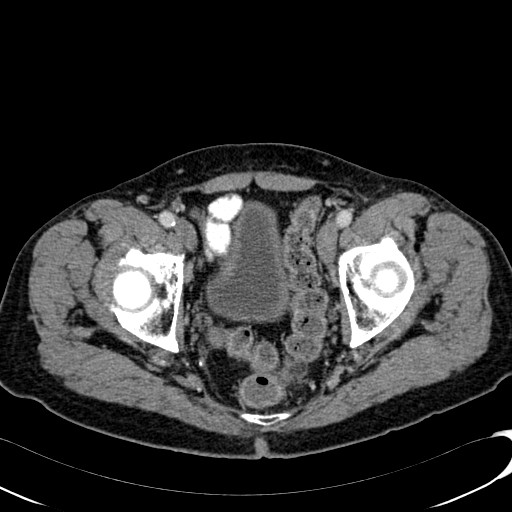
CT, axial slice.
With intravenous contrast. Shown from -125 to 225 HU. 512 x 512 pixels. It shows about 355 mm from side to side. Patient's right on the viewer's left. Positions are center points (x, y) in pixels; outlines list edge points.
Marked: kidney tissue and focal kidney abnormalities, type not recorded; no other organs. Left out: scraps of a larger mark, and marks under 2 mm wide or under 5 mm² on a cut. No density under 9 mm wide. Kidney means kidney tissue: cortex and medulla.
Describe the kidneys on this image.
This slice is roughly 14 cm below the level of the kidneys and shows no kidney.